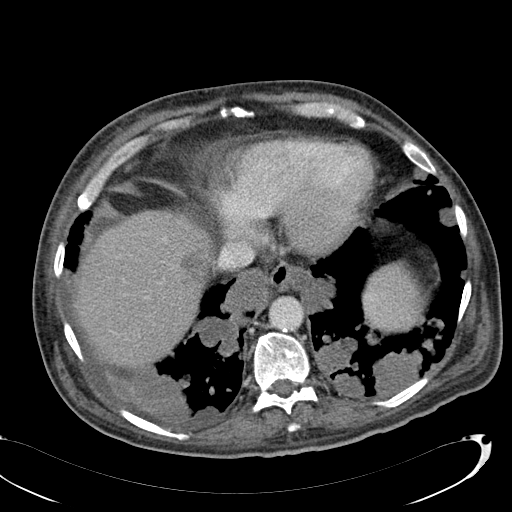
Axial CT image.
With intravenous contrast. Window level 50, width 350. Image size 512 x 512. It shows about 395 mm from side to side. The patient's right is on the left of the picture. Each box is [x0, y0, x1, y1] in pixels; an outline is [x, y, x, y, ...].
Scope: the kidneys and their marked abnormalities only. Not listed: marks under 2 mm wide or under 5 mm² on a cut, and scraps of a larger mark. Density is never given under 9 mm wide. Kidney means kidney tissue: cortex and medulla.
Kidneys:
No kidney is on this slice, which lies roughly 4 cm above the level of the kidneys.